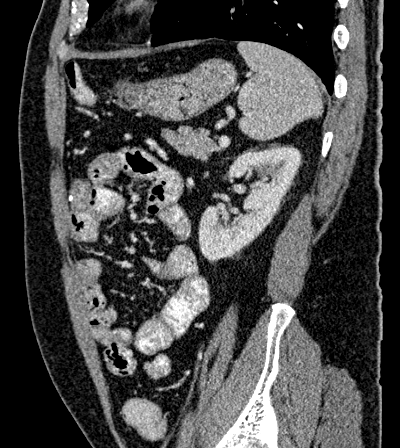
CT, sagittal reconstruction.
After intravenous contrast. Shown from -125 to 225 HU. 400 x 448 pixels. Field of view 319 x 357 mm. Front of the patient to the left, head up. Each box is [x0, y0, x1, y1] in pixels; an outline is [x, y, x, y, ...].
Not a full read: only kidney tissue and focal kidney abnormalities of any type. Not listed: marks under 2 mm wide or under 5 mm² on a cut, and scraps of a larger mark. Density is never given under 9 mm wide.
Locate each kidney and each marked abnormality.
The left renal parenchyma is at [197, 144, 303, 262].
No focal abnormality is marked in the left kidney on this image.